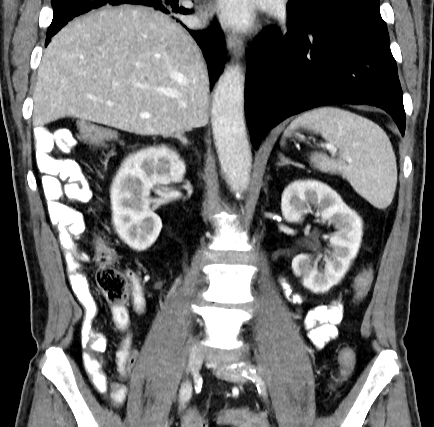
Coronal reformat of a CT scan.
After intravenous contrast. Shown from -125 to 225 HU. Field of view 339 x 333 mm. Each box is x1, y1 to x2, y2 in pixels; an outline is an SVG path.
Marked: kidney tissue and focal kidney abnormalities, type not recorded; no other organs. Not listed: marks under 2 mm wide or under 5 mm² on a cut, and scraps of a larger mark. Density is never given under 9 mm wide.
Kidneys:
Right kidney tissue: outline M152 145H165L168 146L170 149L176 151L185 162L186 170L184 177L178 183L169 185L161 184L156 185L152 188L150 205L153 211L161 219L162 227L156 240L148 248L138 250L132 248L115 229V224L111 214L112 203L110 200V189L112 186V182L125 159L136 151Z. Left kidney tissue: outline M304 179L317 180L331 186L340 194L343 200L358 213V215L363 221L361 229L362 244L358 250V254L355 258L350 271L338 286L326 294H317L305 289L301 284V278L295 276L292 270L293 258L299 254H307L310 257L323 262L325 261L326 257H331L333 255L331 253L327 252L329 238L325 236L326 233H329V235L331 236L333 233L330 227L325 224L324 220L316 212L304 215L300 223L297 224L287 222L282 214L281 195L283 191L288 184L297 180Z.
No focal abnormality is marked in either kidney on this image.